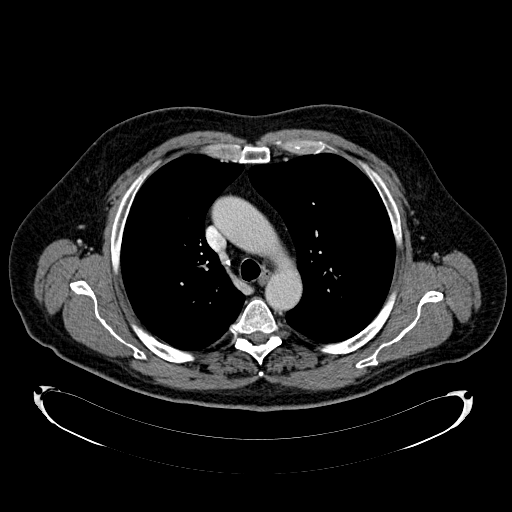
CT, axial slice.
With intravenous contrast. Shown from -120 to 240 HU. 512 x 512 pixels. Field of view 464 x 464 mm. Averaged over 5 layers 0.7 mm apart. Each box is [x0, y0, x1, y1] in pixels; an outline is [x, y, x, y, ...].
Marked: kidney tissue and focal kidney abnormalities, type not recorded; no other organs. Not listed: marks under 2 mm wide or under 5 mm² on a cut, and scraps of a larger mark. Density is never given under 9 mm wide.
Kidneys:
No kidney is on this slice, which lies roughly 20 cm above the level of the kidneys.